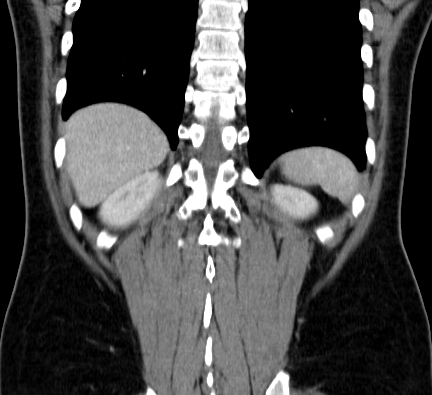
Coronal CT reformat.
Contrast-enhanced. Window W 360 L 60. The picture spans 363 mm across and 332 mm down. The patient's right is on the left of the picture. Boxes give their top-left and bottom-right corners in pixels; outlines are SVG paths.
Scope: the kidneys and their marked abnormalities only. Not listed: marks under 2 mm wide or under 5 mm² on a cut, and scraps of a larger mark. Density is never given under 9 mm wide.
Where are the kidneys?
Right kidney tissue: x1=98 y1=172 x2=162 y2=229. The left renal parenchyma is at x1=269 y1=182 x2=320 y2=221.
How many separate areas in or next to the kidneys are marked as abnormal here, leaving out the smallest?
None.
No focal abnormality is marked in either kidney on this image.